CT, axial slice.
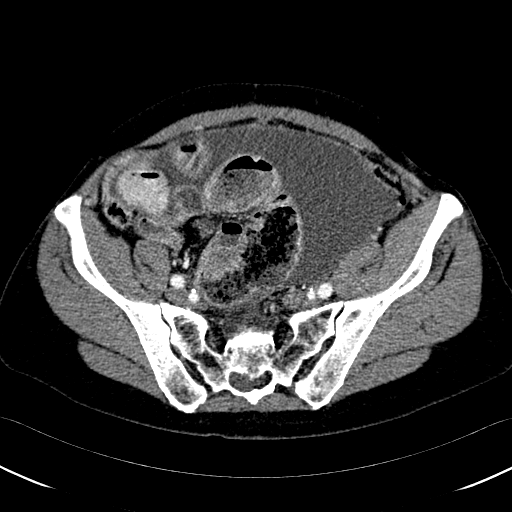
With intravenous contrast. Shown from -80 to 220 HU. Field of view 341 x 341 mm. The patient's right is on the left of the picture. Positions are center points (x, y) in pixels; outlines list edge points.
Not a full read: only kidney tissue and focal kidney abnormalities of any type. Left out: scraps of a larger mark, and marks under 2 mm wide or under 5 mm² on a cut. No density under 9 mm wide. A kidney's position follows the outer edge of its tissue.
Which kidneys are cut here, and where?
The slice lies below the level of the kidneys, by roughly 10 cm; no kidney tissue is cut.
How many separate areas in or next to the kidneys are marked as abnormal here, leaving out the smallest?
None.